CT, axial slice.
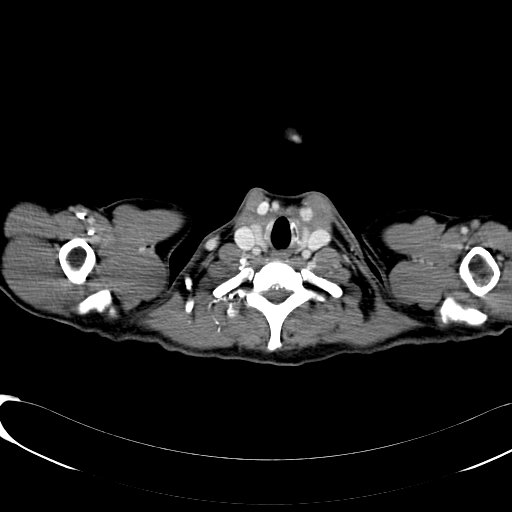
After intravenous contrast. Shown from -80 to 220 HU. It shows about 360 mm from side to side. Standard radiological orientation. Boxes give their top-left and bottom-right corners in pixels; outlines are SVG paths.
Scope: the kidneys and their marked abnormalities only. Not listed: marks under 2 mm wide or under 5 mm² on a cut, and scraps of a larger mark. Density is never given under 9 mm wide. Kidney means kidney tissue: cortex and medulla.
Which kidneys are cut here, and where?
This slice is about 26 cm above the level of the kidneys and shows no kidney.
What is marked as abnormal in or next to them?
None.